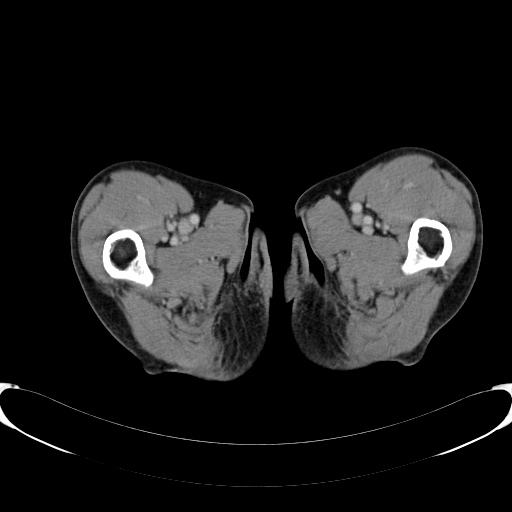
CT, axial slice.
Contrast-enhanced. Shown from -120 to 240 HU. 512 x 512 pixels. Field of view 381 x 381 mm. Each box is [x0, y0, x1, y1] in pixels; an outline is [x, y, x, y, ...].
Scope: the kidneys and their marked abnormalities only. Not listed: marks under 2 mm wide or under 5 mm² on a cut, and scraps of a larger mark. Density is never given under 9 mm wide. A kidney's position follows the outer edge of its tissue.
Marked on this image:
No kidney is on this slice, which lies about 21 cm below the level of the kidneys.